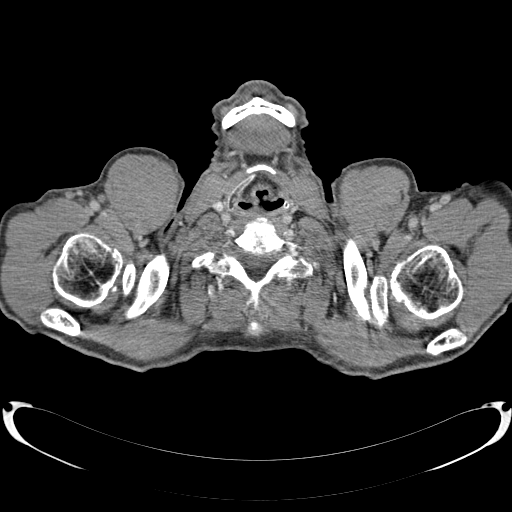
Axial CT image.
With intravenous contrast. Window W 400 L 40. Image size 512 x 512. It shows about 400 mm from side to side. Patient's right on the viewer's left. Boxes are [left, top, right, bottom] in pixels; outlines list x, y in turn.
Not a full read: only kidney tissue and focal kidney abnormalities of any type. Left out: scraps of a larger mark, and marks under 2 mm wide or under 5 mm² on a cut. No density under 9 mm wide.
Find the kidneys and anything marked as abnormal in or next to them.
This slice is roughly 24 cm above the level of the kidneys and shows no kidney.